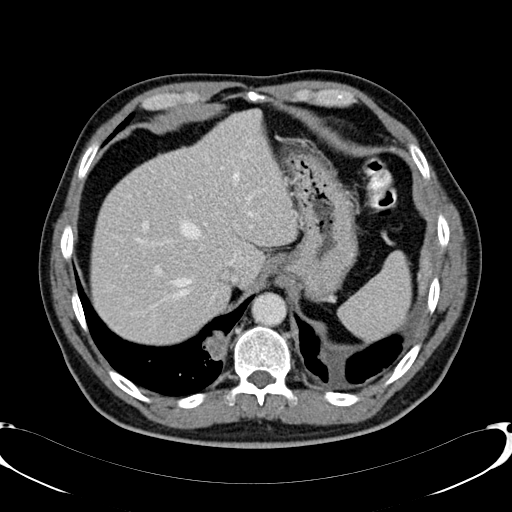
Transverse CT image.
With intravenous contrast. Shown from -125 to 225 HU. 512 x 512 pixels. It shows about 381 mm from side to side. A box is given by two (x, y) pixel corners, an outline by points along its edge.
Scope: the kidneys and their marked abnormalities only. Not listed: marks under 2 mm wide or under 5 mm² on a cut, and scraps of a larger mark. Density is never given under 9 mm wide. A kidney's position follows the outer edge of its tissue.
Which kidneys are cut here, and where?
This slice is about 5 cm above the level of the kidneys and shows no kidney.
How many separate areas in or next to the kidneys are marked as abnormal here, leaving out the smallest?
None.